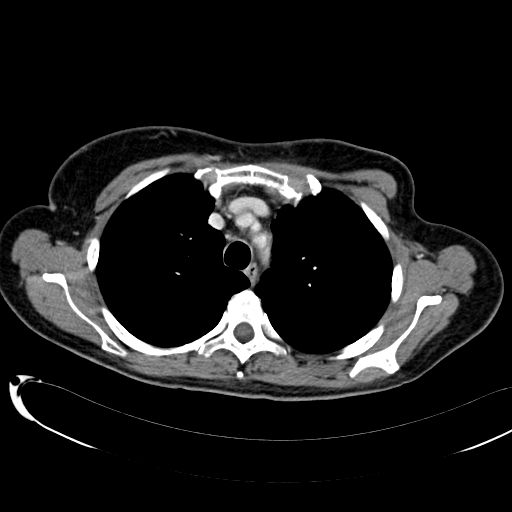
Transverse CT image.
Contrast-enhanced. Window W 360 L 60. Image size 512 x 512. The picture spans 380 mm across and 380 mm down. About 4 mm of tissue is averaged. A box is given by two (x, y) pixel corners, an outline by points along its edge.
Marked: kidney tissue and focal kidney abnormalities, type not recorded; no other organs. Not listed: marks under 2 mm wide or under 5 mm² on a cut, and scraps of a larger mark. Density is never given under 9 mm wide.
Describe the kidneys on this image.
This slice is roughly 19 cm above the level of the kidneys and shows no kidney.